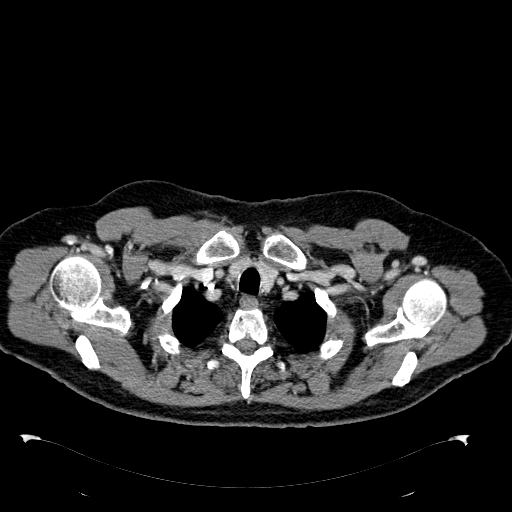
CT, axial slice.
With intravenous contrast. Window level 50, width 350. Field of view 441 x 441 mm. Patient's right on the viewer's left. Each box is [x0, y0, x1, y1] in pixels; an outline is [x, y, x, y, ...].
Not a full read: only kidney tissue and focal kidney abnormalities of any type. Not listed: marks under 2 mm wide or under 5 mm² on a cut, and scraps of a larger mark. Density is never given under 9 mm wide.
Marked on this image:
The slice lies above the level of the kidneys, by about 23 cm; no kidney tissue is cut.